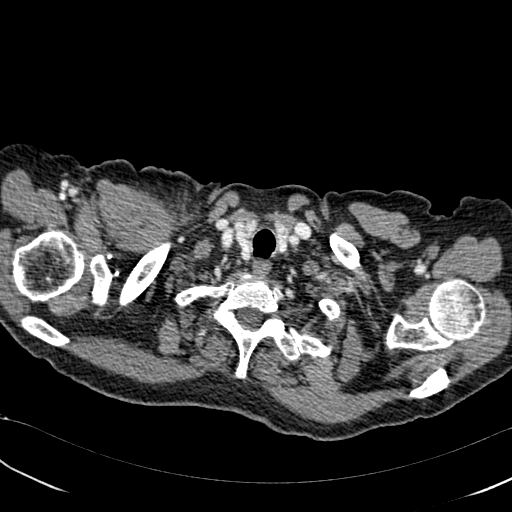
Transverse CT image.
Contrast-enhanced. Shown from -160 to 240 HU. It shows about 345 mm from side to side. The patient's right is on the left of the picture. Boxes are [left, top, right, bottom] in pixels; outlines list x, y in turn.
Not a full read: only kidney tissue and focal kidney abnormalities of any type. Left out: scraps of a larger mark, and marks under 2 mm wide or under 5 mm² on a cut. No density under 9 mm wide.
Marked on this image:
No kidney is on this slice, which lies about 25 cm above the level of the kidney.